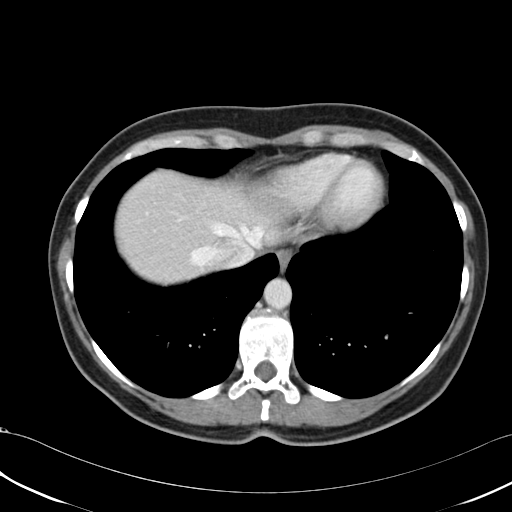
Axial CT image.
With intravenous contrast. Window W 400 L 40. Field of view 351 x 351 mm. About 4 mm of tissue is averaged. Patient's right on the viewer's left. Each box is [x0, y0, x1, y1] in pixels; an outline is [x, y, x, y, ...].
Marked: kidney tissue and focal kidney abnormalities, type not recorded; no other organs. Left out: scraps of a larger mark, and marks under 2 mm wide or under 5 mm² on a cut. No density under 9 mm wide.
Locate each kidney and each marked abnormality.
This slice is about 3 cm above the level of the kidneys and shows no kidney.